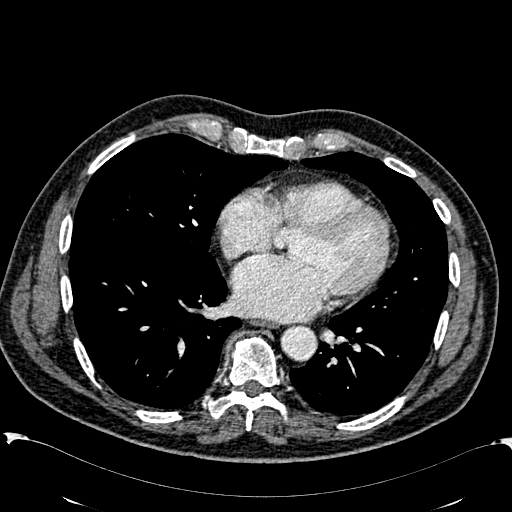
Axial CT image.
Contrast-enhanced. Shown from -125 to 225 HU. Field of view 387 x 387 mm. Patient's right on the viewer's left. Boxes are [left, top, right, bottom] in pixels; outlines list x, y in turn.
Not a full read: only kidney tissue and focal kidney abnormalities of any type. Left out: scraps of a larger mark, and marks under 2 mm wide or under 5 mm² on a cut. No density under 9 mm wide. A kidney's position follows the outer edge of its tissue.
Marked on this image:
No kidney is on this slice, which lies about 9 cm above the level of the kidneys.